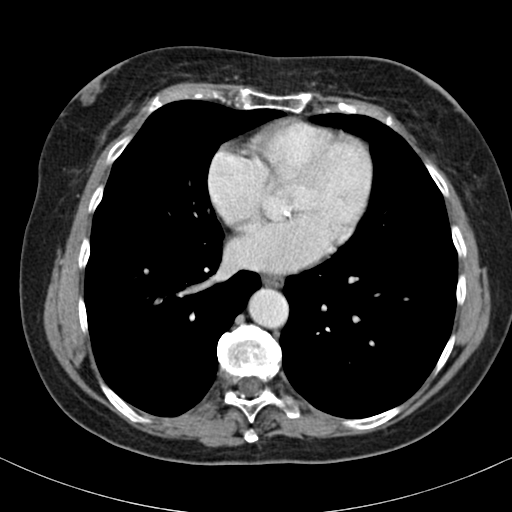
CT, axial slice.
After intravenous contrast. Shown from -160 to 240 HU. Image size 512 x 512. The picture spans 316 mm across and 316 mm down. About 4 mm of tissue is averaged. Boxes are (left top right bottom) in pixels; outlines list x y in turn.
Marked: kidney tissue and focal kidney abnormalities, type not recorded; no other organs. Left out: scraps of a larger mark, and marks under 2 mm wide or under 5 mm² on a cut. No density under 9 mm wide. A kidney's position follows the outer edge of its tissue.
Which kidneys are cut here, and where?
The slice lies above the level of the kidneys, by roughly 4 cm; no kidney tissue is cut.
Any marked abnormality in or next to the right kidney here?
No.
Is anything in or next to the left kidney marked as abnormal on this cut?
No.